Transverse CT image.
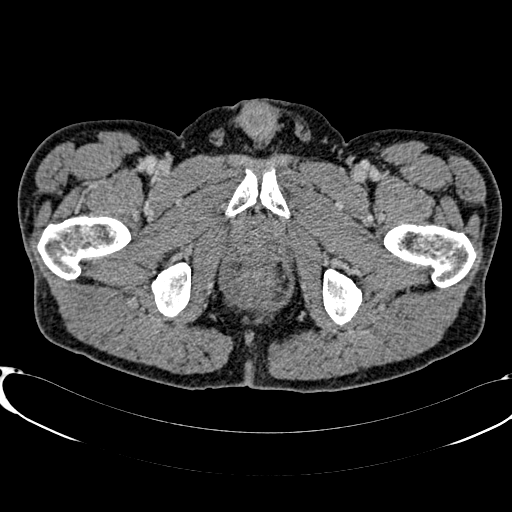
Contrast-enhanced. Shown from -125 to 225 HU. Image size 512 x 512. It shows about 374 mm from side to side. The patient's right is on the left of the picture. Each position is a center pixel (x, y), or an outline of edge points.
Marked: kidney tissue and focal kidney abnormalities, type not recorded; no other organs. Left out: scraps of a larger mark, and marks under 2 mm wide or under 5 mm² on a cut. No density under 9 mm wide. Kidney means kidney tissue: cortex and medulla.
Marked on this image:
This slice is roughly 22 cm below the level of the kidneys and shows no kidney.